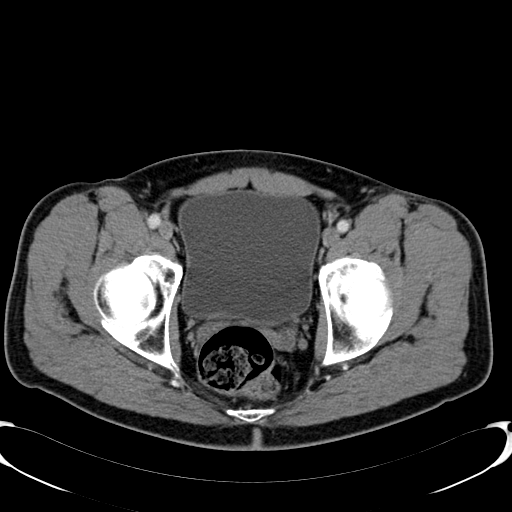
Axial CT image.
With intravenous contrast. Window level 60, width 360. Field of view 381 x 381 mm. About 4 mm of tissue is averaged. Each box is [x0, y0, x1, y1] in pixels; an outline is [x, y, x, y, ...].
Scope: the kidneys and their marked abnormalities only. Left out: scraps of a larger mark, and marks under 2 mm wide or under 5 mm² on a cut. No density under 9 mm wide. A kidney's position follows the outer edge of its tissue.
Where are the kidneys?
The slice lies below the level of the kidneys, by roughly 19 cm; no kidney tissue is cut.
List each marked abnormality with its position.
None.